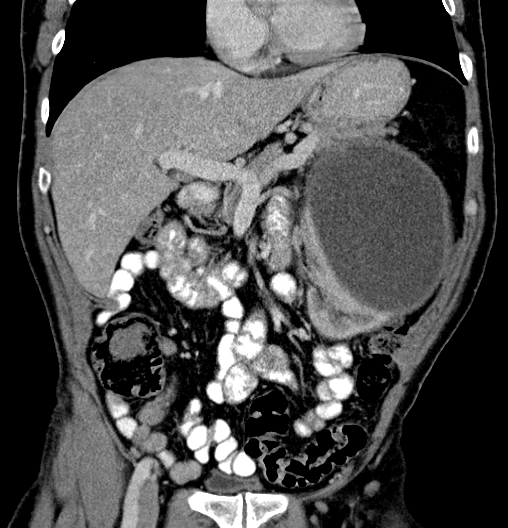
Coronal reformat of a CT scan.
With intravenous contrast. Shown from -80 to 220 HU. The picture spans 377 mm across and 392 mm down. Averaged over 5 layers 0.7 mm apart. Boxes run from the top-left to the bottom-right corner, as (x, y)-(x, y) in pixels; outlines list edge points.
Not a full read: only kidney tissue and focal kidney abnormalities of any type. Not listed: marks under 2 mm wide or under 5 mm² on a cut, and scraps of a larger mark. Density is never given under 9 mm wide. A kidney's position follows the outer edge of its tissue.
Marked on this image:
No right kidney on this image. Left kidney tissue: outline (302, 190) (305, 190) (309, 202) (311, 226) (319, 242) (321, 250) (328, 262) (330, 273) (342, 286) (343, 289) (361, 305) (368, 310) (387, 315) (386, 320) (360, 330) (345, 338) (327, 338) (322, 335) (314, 325) (308, 298) (308, 256) (298, 235) (301, 223) (298, 208).
| Finding and side | Description | Size on this cut | Attenuation | Position |
|---|---|---|---|---|
| focal abnormality, left kidney | - | 140 x 100 mm | attenuation near 20 HU, darker than the nearby kidney tissue (about 95 HU) | outline (342, 136) (368, 136) (377, 138) (389, 142) (414, 155) (431, 170) (442, 190) (448, 205) (448, 219) (450, 231) (448, 234) (446, 243) (449, 253) (445, 270) (432, 297) (426, 300) (421, 306) (409, 313) (396, 316) (387, 316) (377, 312) (369, 311) (349, 296) (330, 274) (328, 264) (322, 254) (319, 243) (312, 231) (310, 223) (309, 203) (304, 190) (304, 184) (309, 170) (325, 155) (331, 143) (338, 137) |